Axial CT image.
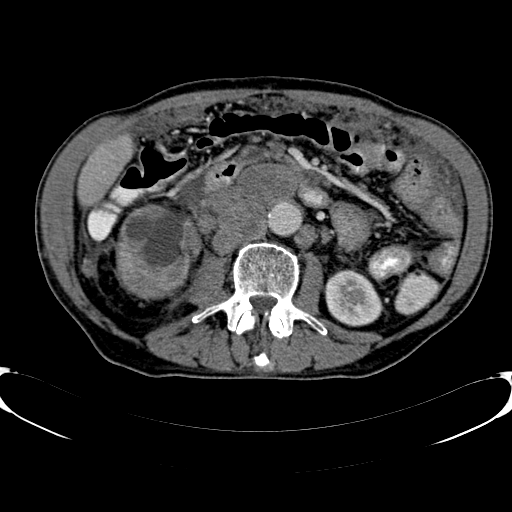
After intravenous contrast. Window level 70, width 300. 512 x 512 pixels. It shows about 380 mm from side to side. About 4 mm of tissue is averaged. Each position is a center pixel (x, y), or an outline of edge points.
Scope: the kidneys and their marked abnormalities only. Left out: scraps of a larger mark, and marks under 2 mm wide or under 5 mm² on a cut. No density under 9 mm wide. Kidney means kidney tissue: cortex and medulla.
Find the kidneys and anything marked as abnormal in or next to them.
Right kidney tissue: in two parts, outline (123, 225) (126, 230) (125, 233) (128, 236) (135, 238) (139, 241) (141, 244) (141, 254) (146, 260) (148, 266) (154, 269) (155, 271) (157, 271) (159, 268) (165, 267) (168, 263) (174, 260) (175, 257) (181, 255) (183, 251) (189, 253) (190, 267) (189, 274) (187, 275) (185, 284) (182, 287) (178, 288) (177, 290) (173, 290) (169, 293) (162, 295) (145, 296) (133, 293) (124, 283) (119, 266) (117, 265) (118, 245) (119, 242) (123, 240) (123, 239) (121, 238) (121, 233) (123, 232) (121, 228) (123, 227) and outline (144, 205) (156, 205) (159, 207) (152, 215) (153, 216) (156, 217) (156, 221) (154, 225) (148, 225) (145, 222) (136, 222) (132, 218) (125, 224) (125, 221) (127, 220) (129, 214) (133, 210) (136, 209) (137, 207) (140, 207). Left kidney tissue: outline (344, 269) (353, 269) (358, 274) (368, 279) (375, 287) (377, 294) (379, 295) (381, 300) (381, 304) (383, 305) (383, 311) (381, 312) (380, 317) (375, 322) (362, 326) (349, 326) (338, 321) (331, 315) (326, 303) (326, 283) (331, 276) (333, 276) (337, 272) (343, 271), at the level of its lower pole.
| Finding and side | Description | Size on this cut | Attenuation | Position |
|---|---|---|---|---|
| focal abnormality, right kidney | seen only at its margin on this cut | - | - | center (121, 239) |